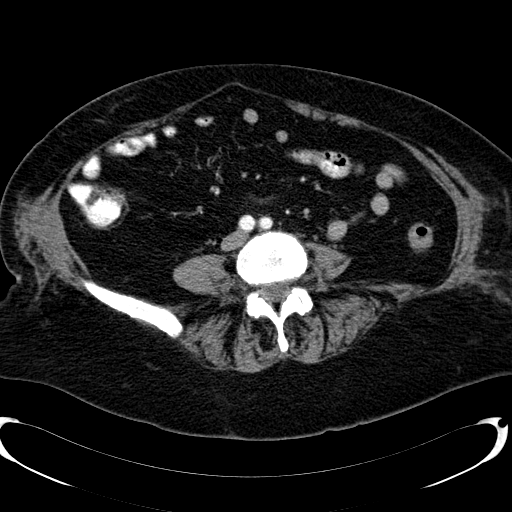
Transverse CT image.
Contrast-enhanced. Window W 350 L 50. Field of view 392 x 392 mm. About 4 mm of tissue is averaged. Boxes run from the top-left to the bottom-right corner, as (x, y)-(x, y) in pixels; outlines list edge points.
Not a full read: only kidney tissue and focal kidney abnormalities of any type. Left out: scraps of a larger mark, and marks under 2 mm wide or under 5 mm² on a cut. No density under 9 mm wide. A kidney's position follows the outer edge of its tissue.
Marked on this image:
This slice is about 3 cm below the level of the kidneys and shows no kidney.